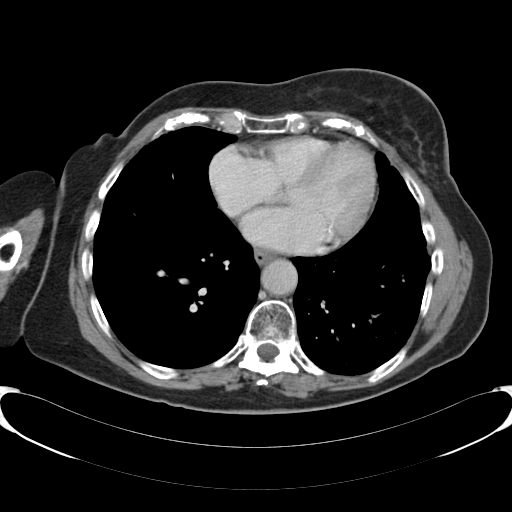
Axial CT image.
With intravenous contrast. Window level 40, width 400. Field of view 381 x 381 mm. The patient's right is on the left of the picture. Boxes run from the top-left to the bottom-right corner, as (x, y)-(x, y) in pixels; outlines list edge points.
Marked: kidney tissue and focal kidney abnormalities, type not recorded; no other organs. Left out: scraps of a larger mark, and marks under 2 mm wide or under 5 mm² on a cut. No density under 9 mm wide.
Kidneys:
No kidney is on this slice, which lies roughly 5 cm above the level of the kidneys.